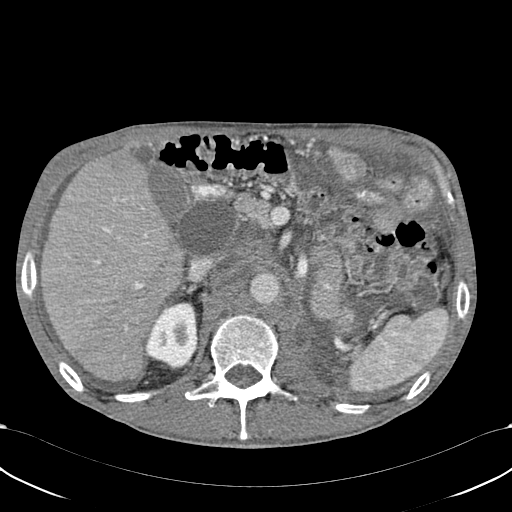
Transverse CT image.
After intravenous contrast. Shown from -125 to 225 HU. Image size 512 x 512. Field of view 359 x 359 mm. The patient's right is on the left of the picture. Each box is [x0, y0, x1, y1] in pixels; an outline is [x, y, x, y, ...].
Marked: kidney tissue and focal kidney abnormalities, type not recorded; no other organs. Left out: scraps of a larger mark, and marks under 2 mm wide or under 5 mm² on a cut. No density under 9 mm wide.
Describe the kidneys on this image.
Right kidney tissue: [143, 303, 199, 369]; the slice crosses its upper third. The left kidney is not seen on this cut.
No lesion is recorded in the right kidney on this cut.